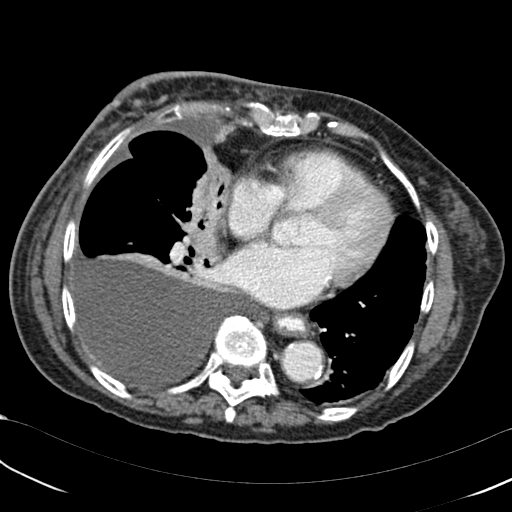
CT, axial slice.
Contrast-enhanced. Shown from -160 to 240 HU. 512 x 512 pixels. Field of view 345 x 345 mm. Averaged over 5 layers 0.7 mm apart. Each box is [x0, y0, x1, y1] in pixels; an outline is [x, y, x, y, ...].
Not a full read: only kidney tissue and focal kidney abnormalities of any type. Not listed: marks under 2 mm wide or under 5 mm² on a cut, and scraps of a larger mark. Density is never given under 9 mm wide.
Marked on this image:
This slice is about 8 cm above the level of the kidney and shows no kidney.